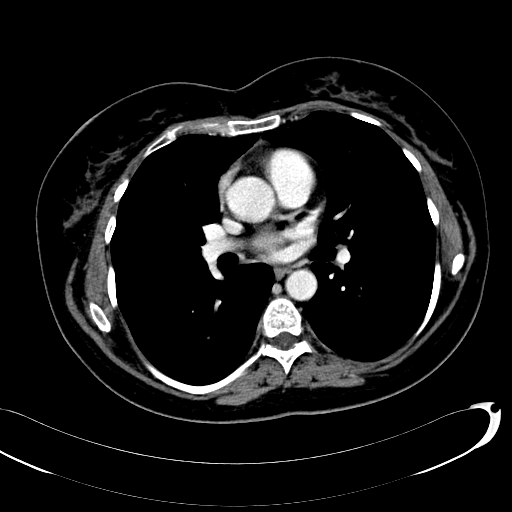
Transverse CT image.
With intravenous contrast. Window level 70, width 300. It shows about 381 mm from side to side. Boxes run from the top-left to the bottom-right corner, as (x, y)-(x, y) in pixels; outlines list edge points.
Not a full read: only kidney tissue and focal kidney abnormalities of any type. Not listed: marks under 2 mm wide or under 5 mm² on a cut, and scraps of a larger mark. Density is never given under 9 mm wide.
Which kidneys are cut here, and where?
The slice lies above the level of the kidneys, by roughly 15 cm; no kidney tissue is cut.
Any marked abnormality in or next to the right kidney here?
No.
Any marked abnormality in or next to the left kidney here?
No.